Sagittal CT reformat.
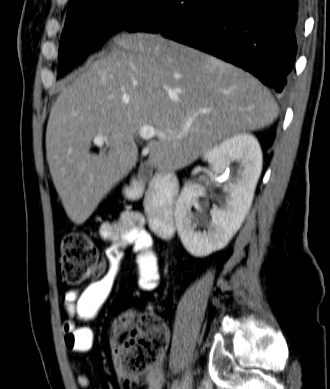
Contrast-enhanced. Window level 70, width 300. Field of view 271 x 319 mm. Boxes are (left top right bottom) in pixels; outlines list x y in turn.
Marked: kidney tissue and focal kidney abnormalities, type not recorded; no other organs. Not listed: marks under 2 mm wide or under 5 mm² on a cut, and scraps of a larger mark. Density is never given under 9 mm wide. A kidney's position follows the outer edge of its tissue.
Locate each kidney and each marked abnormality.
Right kidney tissue: outline (241 134 253 136 258 141 260 149 262 151 262 169 254 191 252 203 248 210 246 218 242 222 233 238 223 249 212 252 208 256 193 256 185 248 178 234 178 231 175 229 175 203 183 188 200 179 203 182 204 188 198 194 197 200 191 209 191 211 197 231 203 232 206 229 210 221 212 220 214 208 226 200 223 186 235 175 240 164 237 162 232 162 222 171 214 172 207 167 205 156 214 147 223 141 233 136).
No lesion is recorded in the right kidney on this cut.